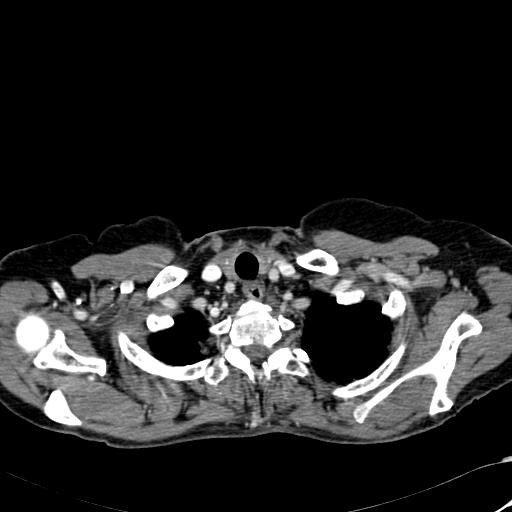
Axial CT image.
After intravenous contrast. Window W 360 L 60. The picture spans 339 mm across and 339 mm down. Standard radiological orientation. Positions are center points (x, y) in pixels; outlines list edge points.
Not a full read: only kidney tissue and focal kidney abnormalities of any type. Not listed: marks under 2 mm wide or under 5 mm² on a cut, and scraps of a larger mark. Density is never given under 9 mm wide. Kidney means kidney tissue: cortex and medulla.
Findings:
This slice is roughly 26 cm above the level of the kidney and shows no kidney.